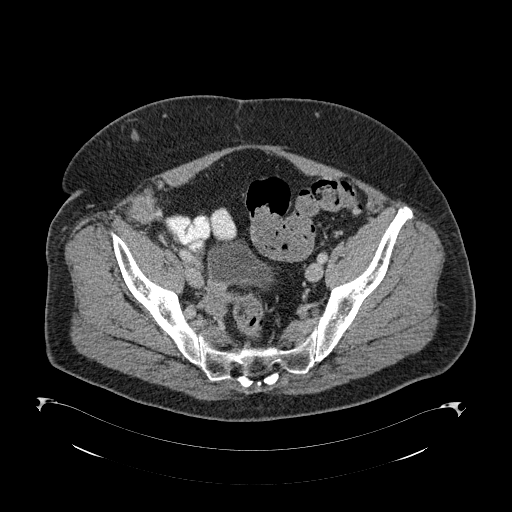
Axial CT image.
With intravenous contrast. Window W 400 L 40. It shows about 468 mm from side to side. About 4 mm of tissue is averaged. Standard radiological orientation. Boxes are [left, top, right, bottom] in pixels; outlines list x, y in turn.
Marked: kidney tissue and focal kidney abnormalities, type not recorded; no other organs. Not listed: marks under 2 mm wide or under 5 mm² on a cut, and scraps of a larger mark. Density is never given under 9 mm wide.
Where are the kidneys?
The slice lies below the level of the kidneys, by roughly 15 cm; no kidney tissue is cut.
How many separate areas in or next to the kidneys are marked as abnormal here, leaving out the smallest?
None.